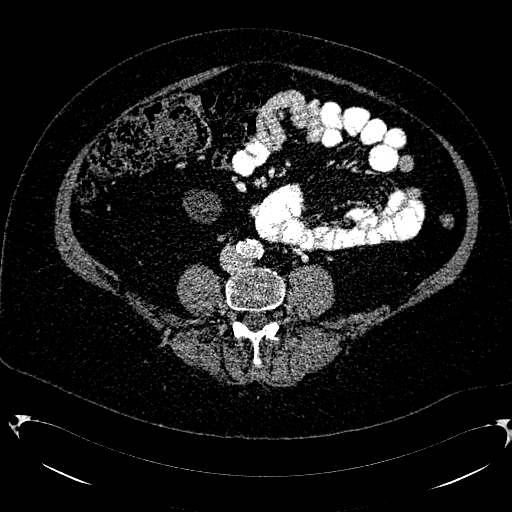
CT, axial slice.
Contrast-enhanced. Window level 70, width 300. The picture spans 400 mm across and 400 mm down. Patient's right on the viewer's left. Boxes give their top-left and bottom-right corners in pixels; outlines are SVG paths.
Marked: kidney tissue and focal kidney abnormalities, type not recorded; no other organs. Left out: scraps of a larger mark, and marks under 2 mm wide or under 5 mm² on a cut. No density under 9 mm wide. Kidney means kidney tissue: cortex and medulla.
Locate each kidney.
No right kidney tissue is outlined on this cut, only the focal lesion. No left kidney on this image.
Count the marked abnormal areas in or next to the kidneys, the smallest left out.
One.
- Focal lesion of the right kidney, 27 x 24 mm, at x1=186 y1=190 x2=221 y2=222; average density 0 HU.